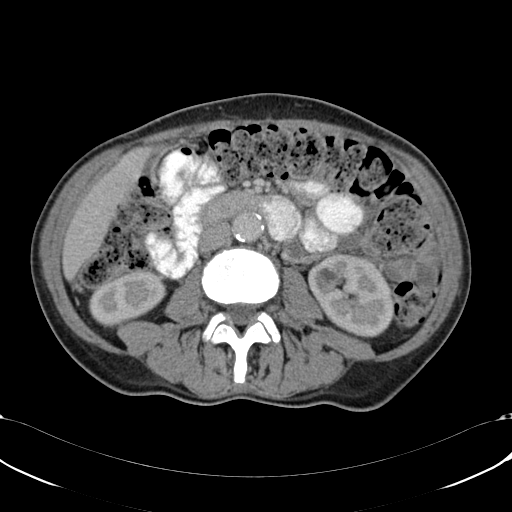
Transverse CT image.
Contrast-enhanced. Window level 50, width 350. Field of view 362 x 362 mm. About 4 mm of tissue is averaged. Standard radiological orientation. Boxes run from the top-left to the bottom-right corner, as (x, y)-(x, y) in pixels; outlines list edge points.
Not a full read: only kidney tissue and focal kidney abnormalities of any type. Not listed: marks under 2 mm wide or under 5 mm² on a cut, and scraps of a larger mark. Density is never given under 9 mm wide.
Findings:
Right kidney tissue: (88, 271)-(169, 328), cut through its lower third. Left kidney (306, 253)-(394, 338), cut through its lower third.
[{"finding": "abnormality", "kidney": "left", "site": "anteromedial part", "size": "12 x 8 mm", "location": "(319, 268)-(338, 283)"}]
No abnormality is recorded in the right kidney on this cut.